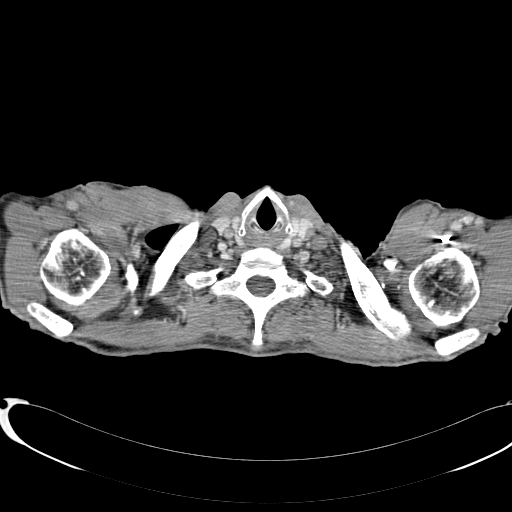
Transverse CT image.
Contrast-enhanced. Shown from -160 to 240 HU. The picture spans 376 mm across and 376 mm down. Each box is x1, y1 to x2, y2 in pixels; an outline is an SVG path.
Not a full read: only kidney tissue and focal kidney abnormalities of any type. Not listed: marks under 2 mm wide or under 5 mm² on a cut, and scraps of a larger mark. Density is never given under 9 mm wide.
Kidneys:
The slice lies above the level of the kidneys, by about 27 cm; no kidney tissue is cut.